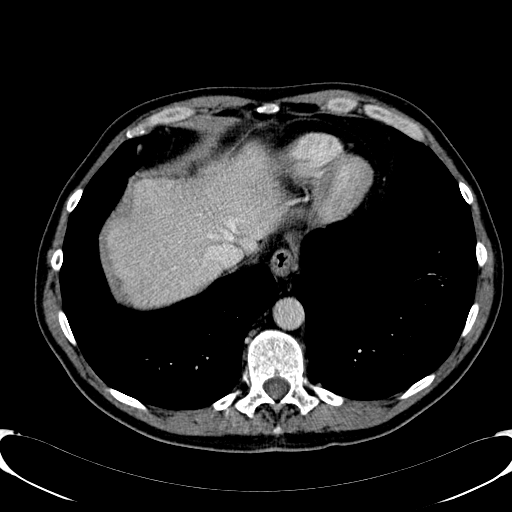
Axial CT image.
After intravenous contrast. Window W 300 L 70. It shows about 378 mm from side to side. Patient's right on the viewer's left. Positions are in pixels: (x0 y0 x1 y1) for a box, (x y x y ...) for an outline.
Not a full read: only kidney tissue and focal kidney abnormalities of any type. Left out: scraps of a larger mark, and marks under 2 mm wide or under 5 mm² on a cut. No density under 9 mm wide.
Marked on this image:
This slice is about 5 cm above the level of the kidney and shows no kidney.